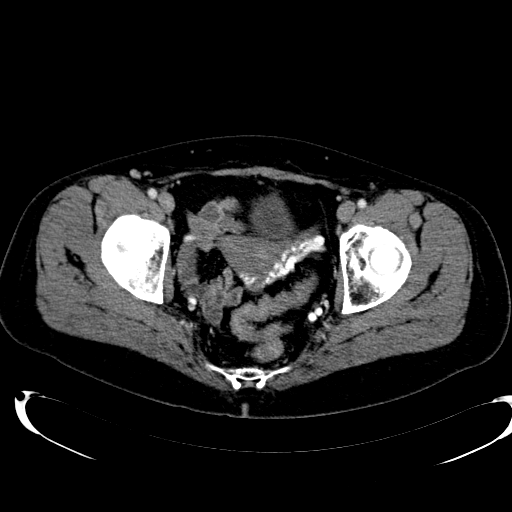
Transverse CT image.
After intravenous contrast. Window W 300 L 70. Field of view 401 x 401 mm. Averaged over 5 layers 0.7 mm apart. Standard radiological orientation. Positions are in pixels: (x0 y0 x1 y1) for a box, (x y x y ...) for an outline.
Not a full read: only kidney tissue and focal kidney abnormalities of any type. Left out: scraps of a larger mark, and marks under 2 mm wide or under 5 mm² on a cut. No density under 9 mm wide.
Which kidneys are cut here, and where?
The slice lies below the level of the kidneys, by about 11 cm; no kidney tissue is cut.
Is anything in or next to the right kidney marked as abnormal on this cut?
No.
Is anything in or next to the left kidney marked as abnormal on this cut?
No.